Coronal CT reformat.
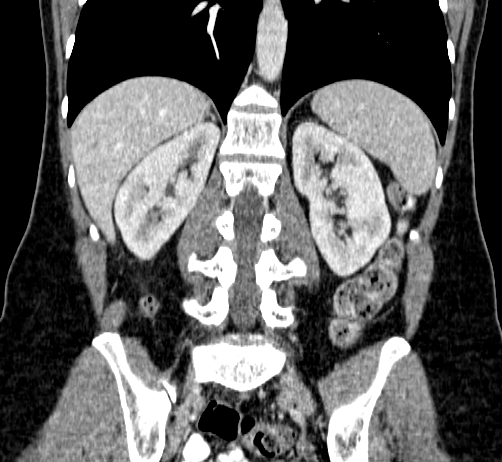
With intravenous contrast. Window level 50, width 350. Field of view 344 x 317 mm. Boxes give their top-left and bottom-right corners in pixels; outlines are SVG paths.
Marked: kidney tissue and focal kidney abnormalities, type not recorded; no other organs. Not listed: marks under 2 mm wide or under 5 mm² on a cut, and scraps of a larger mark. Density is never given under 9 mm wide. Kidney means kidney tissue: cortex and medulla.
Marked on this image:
Right kidney tissue: outline M199 123H216L220 131L218 146L215 155L212 159L211 166L209 168L208 177L206 179L204 190L190 209L186 217L179 225V227L174 231L169 240L160 248L158 252L152 258H139L126 245L123 240L120 229L117 225L114 214L117 193L123 182L126 180V178L131 174L133 169L142 160L151 153H153L158 147L165 142H168L184 131L190 129L191 127Z. Left kidney tissue: outline M303 123H310L312 125L325 127L326 129L339 134L360 147L374 167L384 190L386 207L390 214L389 236L376 251L373 257L363 267L351 276H339L334 271H332L329 264L326 262L311 231L309 202L296 188L294 174L292 172L293 136L297 127Z.
No focal abnormality is marked in either kidney on this image.